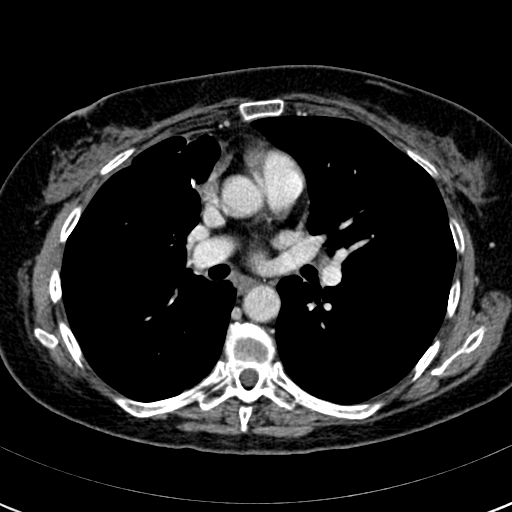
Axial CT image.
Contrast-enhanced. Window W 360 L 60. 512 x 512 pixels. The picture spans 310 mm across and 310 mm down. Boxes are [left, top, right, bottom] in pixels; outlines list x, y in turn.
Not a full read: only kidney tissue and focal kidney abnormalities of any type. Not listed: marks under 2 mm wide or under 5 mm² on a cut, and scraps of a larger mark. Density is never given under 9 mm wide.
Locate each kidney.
No kidney is on this slice, which lies roughly 12 cm above the level of the kidneys.
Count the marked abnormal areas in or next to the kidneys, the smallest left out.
None.